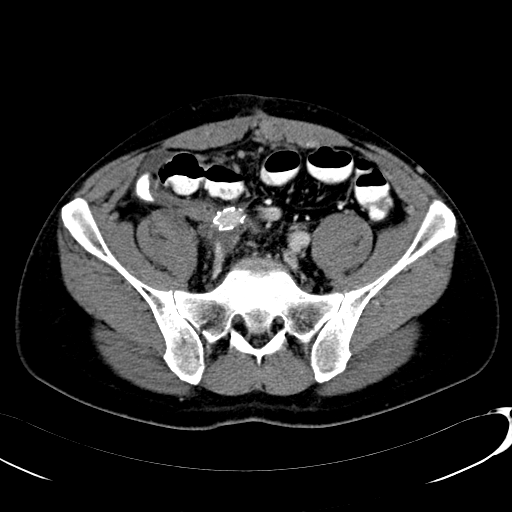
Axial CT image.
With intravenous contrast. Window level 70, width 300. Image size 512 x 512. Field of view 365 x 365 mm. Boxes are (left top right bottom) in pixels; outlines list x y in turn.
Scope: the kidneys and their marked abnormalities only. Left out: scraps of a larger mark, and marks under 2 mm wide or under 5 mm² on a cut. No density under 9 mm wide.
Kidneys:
The slice lies below the level of the kidneys, by roughly 9 cm; no kidney tissue is cut.